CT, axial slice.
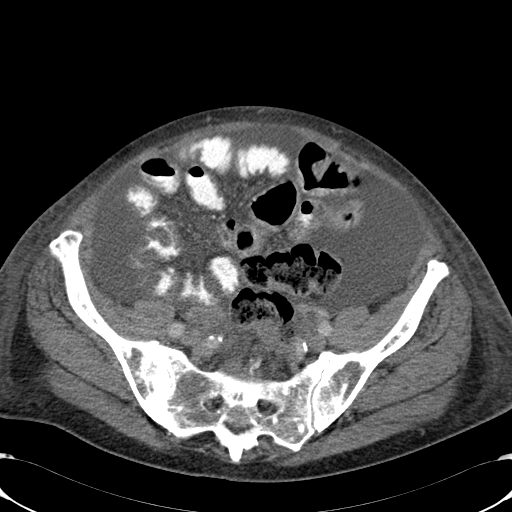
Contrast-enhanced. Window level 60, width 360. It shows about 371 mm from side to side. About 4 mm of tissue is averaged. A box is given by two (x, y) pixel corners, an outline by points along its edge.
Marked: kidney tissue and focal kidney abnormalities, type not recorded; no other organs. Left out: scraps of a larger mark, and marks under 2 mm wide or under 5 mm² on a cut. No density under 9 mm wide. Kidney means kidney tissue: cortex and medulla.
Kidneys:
This slice is about 8 cm below the level of the kidneys and shows no kidney.